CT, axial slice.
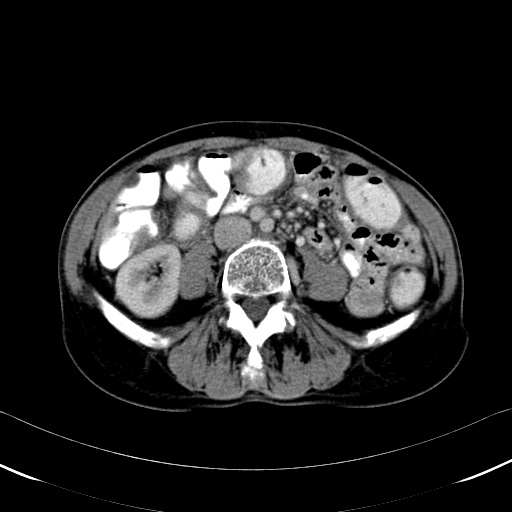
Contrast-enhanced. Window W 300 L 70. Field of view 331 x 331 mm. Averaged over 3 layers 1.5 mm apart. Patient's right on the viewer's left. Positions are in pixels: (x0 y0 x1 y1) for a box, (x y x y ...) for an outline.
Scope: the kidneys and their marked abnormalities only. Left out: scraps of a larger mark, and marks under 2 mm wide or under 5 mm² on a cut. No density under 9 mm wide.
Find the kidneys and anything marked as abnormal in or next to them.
Right kidney tissue: outline (159 243 173 244 179 249 179 254 181 255 181 266 179 267 179 292 176 295 175 302 170 306 170 308 167 311 162 312 158 316 142 316 138 312 128 308 121 300 118 299 114 282 116 281 116 277 118 276 119 271 127 264 131 258 137 255 139 252 143 251 145 247). The left kidney is not seen on this cut.
No focal abnormality is marked in the right kidney on this image.